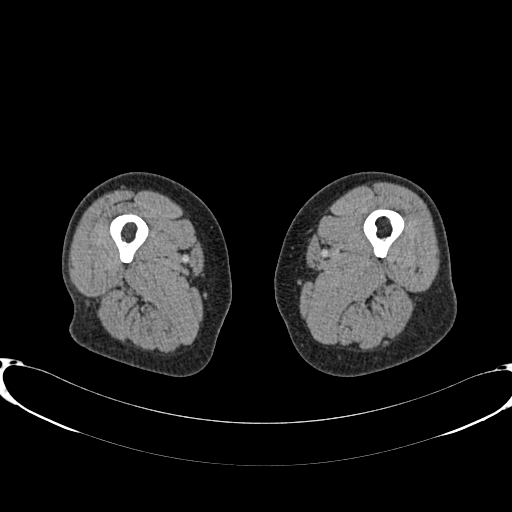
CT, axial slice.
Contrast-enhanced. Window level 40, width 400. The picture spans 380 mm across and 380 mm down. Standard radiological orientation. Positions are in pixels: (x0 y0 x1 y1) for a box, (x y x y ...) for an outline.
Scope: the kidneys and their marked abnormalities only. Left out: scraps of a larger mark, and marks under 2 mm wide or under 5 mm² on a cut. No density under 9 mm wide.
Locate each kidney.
This slice is roughly 36 cm below the level of the kidneys and shows no kidney.
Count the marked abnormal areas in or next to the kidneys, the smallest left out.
None.